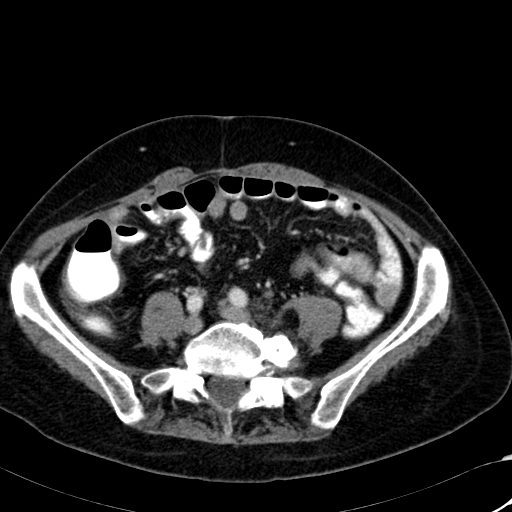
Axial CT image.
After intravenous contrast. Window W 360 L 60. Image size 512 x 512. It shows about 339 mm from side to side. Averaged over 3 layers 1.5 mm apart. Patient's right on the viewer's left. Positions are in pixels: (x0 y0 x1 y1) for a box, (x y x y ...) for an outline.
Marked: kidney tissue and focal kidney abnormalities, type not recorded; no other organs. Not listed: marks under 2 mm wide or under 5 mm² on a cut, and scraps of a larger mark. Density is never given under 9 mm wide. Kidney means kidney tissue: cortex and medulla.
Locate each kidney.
No kidney is on this slice, which lies about 5 cm below the level of the kidney.
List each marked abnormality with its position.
None.